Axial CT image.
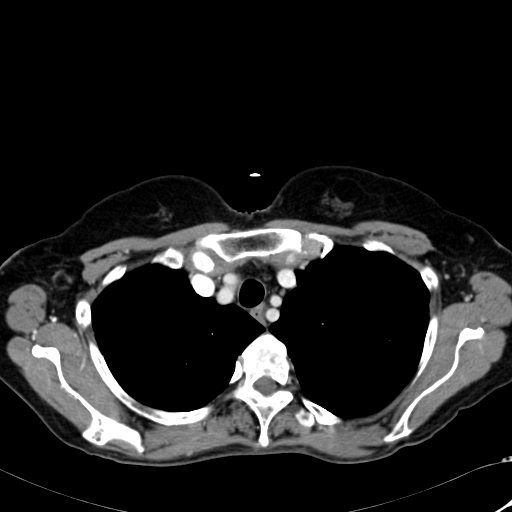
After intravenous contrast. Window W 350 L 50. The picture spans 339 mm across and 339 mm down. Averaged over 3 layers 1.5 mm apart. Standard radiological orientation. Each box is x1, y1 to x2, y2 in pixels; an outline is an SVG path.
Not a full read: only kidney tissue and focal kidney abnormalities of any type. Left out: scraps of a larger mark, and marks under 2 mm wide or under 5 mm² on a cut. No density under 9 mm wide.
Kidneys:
This slice is about 23 cm above the level of the kidney and shows no kidney.